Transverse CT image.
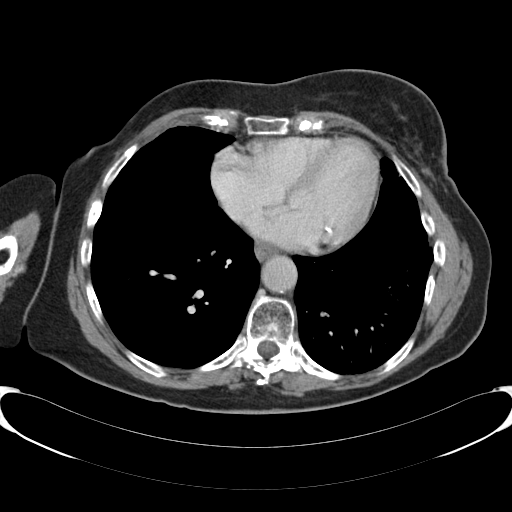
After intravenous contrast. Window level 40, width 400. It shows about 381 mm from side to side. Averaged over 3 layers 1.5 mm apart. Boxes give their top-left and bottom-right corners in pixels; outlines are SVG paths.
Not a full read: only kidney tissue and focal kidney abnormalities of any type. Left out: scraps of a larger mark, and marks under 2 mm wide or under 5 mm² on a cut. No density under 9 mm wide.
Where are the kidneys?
This slice is roughly 4 cm above the level of the kidneys and shows no kidney.
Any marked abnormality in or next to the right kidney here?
No.
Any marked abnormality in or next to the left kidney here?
No.